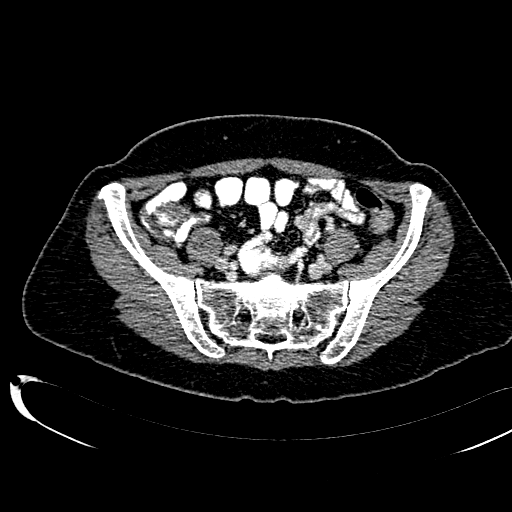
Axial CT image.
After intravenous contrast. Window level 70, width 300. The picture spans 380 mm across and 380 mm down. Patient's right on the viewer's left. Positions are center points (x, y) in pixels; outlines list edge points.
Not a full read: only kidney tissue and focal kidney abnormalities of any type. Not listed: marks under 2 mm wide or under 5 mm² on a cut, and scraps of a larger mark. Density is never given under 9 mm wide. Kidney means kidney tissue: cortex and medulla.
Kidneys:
No kidney is on this slice, which lies roughly 8 cm below the level of the kidneys.